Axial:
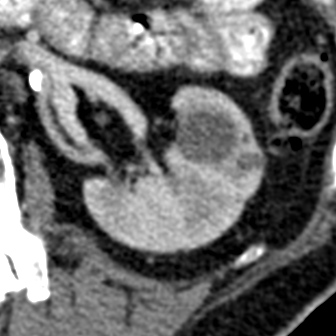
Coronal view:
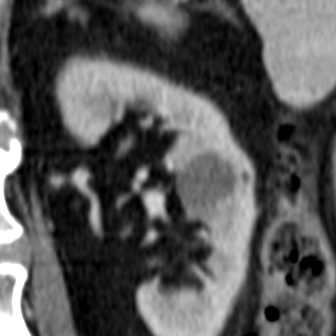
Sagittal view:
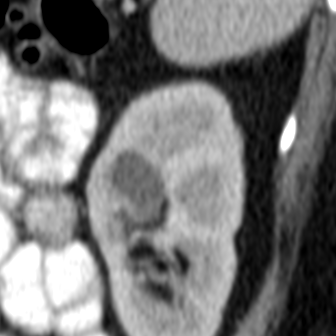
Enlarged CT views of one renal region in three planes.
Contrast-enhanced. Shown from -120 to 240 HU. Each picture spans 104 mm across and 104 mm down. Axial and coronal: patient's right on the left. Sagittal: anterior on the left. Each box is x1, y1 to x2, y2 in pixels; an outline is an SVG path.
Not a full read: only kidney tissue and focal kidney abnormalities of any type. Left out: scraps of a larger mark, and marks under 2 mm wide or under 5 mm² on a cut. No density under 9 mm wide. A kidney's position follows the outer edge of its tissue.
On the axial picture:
Left kidney tissue: outline M196 87L212 89L214 93L226 96L250 120L251 131L243 135V139L245 141L250 137L256 139L260 153L243 154L239 160V166L244 169L249 167L263 168V179L259 182L256 193L246 201L245 206L239 210L237 221L219 239L209 241L201 248H193L190 252H144L141 248H131L125 246L120 241L111 239L86 211L84 206V181L115 180L129 189H135L144 176L154 174L156 170L165 167V150L177 142L192 158L201 163L218 165L232 153L238 136L234 125L222 113L194 111L184 115L180 119L172 113V100L183 89H193Z, at the level of its mid portion.
Abnormality of the left kidney, anterior part, 20 by 17 mm, at x1=174 y1=109 x2=239 y2=167; average density 25 HU, lower than the kidney tissue beside it (about 115 HU). 9 by 6 mm abnormality of the left kidney, lateral part, at x1=237 y1=152 x2=269 y2=171.
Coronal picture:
Left kidney tissue: outline M82 60H104L116 65L131 67L146 74L156 76L168 84L182 87L196 95L204 97L224 118L234 141L242 149L252 166V173L246 172L242 176L245 181L252 180L255 184L256 219L247 257V272L243 289L218 335H155L139 312L137 296L139 287L152 279H158L168 287L186 285L192 282L193 273L205 263L208 253L202 232V221L194 209L197 207H209L217 198H227L232 195L236 182L232 166L214 155L208 154L192 160L186 166L184 173H177L172 151L171 135L155 116L145 107L139 105L131 106L97 143L92 145L77 143L66 131L58 104L57 92L66 68Z.
19 by 16 mm abnormality of the left kidney, mid portion, at x1=174 y1=152 x2=238 y2=209. Left renal abnormality, at x1=239 y1=169 x2=252 y2=185; smaller than 5 mm in this plane.
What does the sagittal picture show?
Left kidney tissue: x1=83 y1=80 x2=248 y2=335.
Abnormality of the left kidney, anterior mid portion, 19 by 13 mm, at x1=108 y1=150 x2=167 y2=209.
Axial x1=174 y1=109 x2=239 y2=167, coronal x1=174 y1=152 x2=238 y2=209 and sagittal x1=108 y1=150 x2=167 y2=209 show the same abnormality: left kidney, anterolateral mid portion, transverse 19 mm, AP 17 mm, craniocaudal 17 mm.